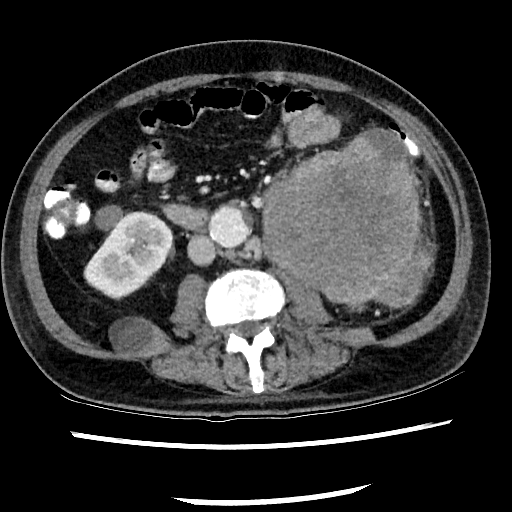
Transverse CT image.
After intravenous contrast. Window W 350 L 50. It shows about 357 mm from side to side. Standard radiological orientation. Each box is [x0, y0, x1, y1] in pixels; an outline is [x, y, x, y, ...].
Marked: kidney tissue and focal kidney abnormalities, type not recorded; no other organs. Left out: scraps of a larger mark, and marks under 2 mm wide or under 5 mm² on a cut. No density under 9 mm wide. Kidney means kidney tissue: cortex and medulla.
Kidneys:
Right kidney tissue: outline [136, 212, 149, 214, 163, 222, 172, 234, 173, 244, 161, 267, 144, 285, 127, 296, 115, 298, 101, 291, 89, 282, 86, 275, 87, 267, 97, 251, 104, 243, 104, 241, 109, 236, 111, 230, 114, 229, 121, 219, 124, 218, 126, 215, 134, 214]; the slice crosses its lower third. No left kidney tissue is outlined on this cut, only the focal lesion.
21 by 17 mm focal lesion of the right kidney, anterolateral part, outline [107, 206, 117, 206, 121, 208, 123, 211, 123, 214, 125, 216, 116, 226, 116, 228, 110, 231, 109, 230, 105, 231, 100, 229, 96, 225, 95, 222, 95, 218, 97, 216, 97, 212, 102, 208]; attenuation near 45 HU, hypodense to the adjacent parenchyma (165 HU).
128 by 124 mm focal lesion of the left kidney, outline [375, 128, 393, 132, 393, 135, 399, 136, 404, 141, 409, 150, 415, 165, 418, 178, 419, 199, 421, 203, 422, 218, 422, 237, 420, 240, 425, 246, 430, 247, 432, 251, 432, 257, 426, 270, 423, 284, 415, 300, 409, 305, 403, 307, 387, 307, 377, 300, 367, 301, 352, 306, 342, 302, 330, 301, 326, 299, 326, 296, 323, 296, 314, 291, 301, 287, 291, 279, 267, 253, 263, 245, 262, 238, 264, 228, 263, 222, 265, 199, 271, 186, 275, 182, 311, 157, 329, 150, 342, 151, 352, 144, 357, 137, 365, 133, 366, 131]; about 55 HU inside.